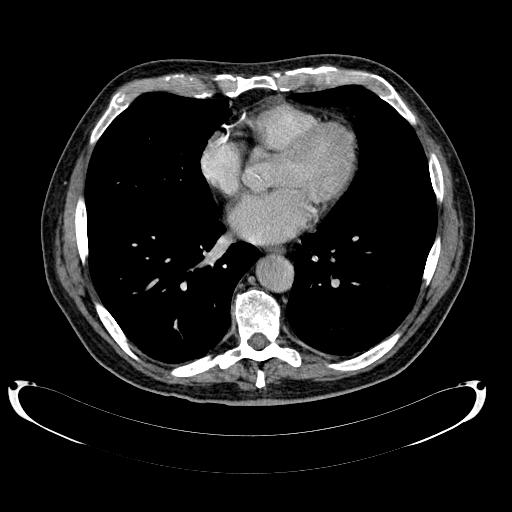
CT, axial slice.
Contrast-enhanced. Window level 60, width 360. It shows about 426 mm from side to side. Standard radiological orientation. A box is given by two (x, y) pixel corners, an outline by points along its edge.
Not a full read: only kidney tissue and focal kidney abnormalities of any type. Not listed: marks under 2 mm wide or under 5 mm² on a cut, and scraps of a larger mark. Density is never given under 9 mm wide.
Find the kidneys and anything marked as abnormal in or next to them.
The slice lies above the level of the kidneys, by roughly 9 cm; no kidney tissue is cut.